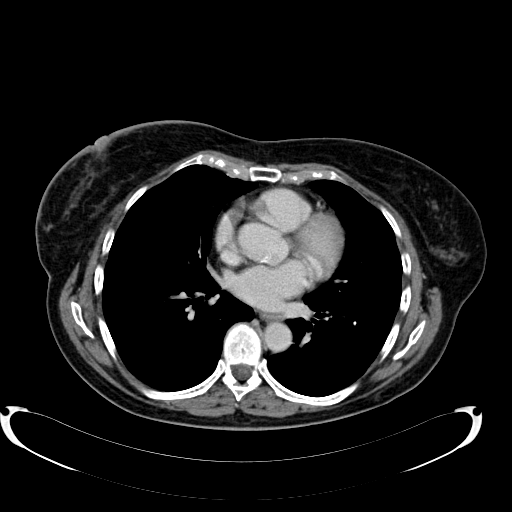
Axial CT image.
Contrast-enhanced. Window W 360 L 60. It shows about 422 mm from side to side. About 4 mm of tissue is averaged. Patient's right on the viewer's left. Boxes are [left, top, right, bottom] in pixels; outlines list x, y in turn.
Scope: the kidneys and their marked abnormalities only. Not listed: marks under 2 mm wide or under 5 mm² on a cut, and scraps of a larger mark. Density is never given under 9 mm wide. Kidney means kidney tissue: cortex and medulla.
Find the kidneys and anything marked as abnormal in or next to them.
The slice lies above the level of the kidneys, by about 10 cm; no kidney tissue is cut.